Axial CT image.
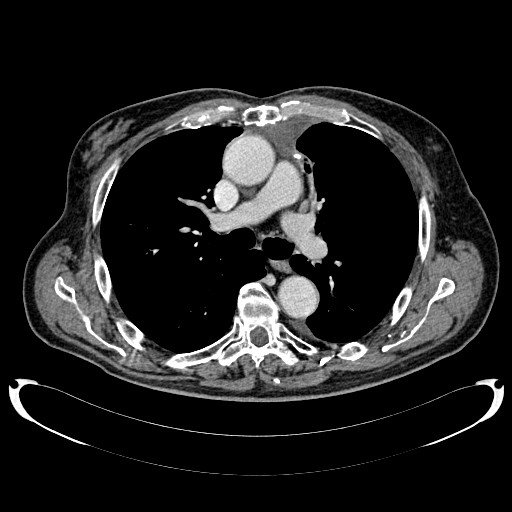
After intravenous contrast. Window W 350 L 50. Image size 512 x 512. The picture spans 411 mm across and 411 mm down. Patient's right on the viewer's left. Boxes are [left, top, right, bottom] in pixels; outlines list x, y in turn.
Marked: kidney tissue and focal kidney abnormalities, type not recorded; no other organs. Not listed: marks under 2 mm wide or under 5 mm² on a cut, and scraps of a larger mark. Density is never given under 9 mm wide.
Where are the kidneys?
No kidney is on this slice, which lies roughly 16 cm above the level of the kidneys.
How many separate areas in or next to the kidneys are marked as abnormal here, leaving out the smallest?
None.